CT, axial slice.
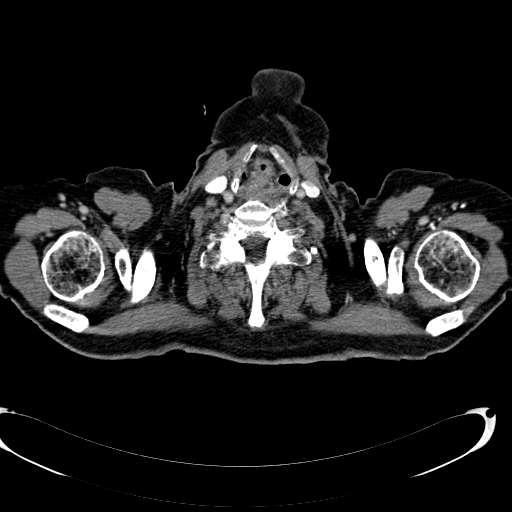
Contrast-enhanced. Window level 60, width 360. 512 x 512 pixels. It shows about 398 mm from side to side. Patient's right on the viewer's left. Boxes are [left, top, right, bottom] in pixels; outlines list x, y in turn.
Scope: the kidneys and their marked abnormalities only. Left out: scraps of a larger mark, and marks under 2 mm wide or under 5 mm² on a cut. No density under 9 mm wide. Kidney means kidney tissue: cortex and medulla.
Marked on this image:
The slice lies above the level of the kidneys, by roughly 27 cm; no kidney tissue is cut.